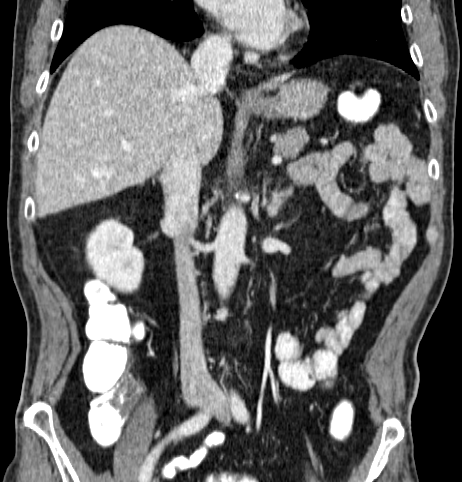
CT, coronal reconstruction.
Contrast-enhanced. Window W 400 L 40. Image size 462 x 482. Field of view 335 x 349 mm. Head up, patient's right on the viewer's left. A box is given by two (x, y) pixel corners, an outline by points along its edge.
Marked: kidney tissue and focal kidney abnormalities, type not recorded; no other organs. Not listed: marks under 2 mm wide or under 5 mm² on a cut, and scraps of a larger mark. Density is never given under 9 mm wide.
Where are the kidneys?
Right kidney tissue: outline (111, 220) (126, 226) (131, 230) (133, 236) (132, 243) (142, 253) (142, 277) (140, 279) (139, 285) (134, 292) (121, 292) (112, 284) (108, 283) (106, 280) (100, 277) (95, 264) (89, 259) (86, 254) (87, 244) (91, 239) (93, 232) (100, 224) (103, 224). No left kidney on this image.
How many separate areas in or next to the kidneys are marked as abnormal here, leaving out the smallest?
None.
No abnormality is recorded in the right kidney on this cut.